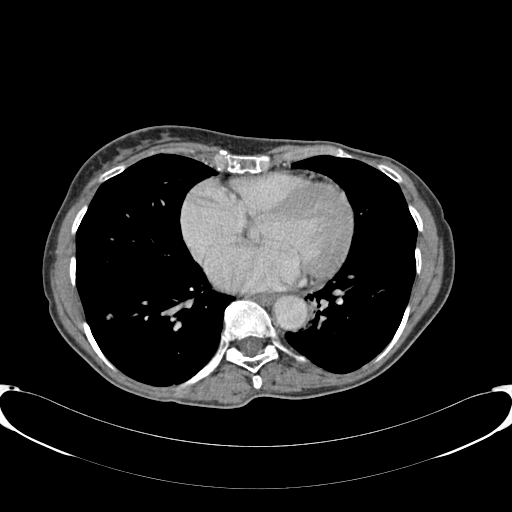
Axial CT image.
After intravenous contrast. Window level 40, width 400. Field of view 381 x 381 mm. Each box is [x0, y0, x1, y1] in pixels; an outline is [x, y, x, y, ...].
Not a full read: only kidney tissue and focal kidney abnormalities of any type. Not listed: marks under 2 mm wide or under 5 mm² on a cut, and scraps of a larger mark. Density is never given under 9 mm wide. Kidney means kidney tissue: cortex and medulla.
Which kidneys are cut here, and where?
No kidney is on this slice, which lies roughly 8 cm above the level of the kidneys.
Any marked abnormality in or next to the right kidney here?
No.
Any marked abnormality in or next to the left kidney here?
No.